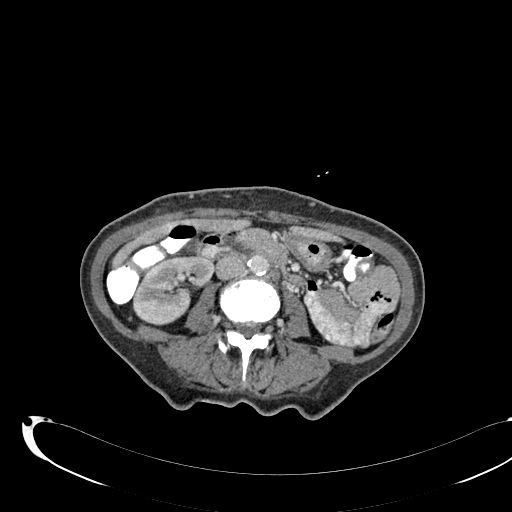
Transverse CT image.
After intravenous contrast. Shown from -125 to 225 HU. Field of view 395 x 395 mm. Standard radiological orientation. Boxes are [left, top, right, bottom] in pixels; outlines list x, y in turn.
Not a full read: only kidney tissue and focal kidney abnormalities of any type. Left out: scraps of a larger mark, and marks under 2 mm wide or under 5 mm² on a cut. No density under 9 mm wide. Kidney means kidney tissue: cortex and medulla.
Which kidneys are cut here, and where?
The right renal parenchyma is at [132, 255, 216, 326]. No left kidney on this image.
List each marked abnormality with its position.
No focal abnormality is recorded in the right kidney on this cut.